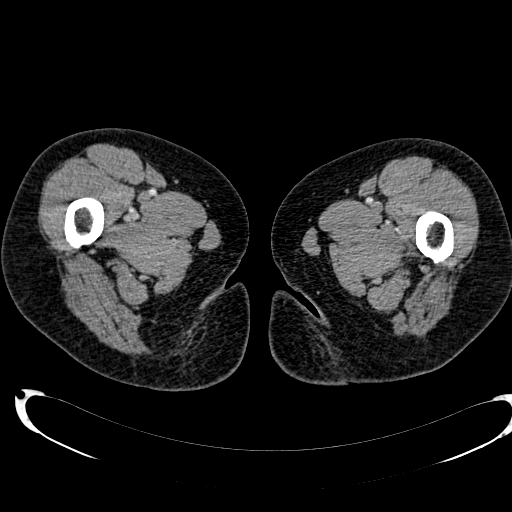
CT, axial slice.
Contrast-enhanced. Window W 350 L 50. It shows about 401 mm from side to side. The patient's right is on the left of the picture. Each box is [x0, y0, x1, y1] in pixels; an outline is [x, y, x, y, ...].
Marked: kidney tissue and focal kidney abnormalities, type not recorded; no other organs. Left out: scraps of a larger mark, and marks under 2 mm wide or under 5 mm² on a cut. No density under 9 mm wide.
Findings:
The slice lies below the level of the kidneys, by about 24 cm; no kidney tissue is cut.